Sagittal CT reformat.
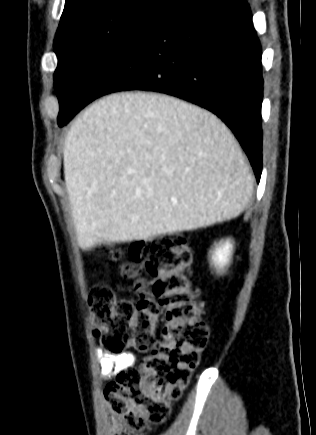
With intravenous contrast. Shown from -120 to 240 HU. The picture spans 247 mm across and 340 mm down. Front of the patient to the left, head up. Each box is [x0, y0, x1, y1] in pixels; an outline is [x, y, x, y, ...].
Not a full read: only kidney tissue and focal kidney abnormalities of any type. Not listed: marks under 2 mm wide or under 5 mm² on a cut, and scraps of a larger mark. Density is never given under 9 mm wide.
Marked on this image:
Right kidney tissue: outline [224, 240, 230, 240, 234, 246, 234, 250, 230, 255, 227, 266, 223, 270, 219, 270, 214, 264, 212, 252].
The right kidney shows no marked abnormality here.